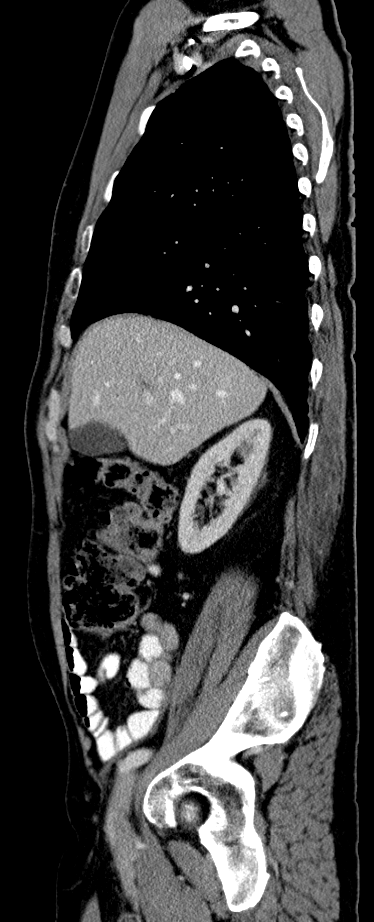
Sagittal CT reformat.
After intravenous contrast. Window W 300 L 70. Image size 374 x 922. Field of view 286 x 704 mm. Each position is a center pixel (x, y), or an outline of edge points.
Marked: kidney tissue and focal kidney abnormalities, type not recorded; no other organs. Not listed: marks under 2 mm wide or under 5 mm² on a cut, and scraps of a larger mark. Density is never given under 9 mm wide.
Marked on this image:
Right kidney tissue: outline (257, 417) (264, 419) (270, 424) (272, 429) (272, 437) (269, 443) (269, 449) (264, 469) (260, 475) (260, 479) (255, 488) (255, 491) (252, 494) (250, 501) (229, 531) (219, 540) (201, 553) (185, 553) (178, 542) (178, 519) (180, 513) (180, 506) (186, 491) (188, 479) (193, 468) (200, 457) (214, 444) (231, 433) (244, 422).
No focal abnormality is marked in the right kidney on this image.